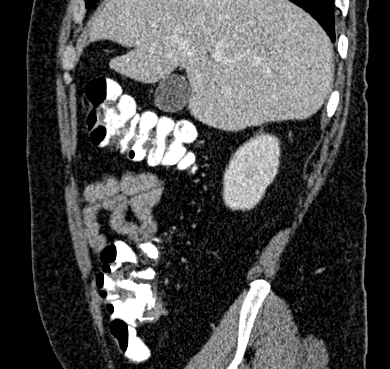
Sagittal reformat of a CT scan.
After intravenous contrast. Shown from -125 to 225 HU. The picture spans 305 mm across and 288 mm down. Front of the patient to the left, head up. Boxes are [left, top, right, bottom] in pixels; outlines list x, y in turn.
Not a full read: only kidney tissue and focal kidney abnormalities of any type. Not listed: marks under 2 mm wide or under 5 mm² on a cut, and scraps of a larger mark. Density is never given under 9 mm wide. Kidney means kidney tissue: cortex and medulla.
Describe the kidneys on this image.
Right kidney [222, 132, 281, 211].
No focal abnormality is marked in the right kidney on this image.